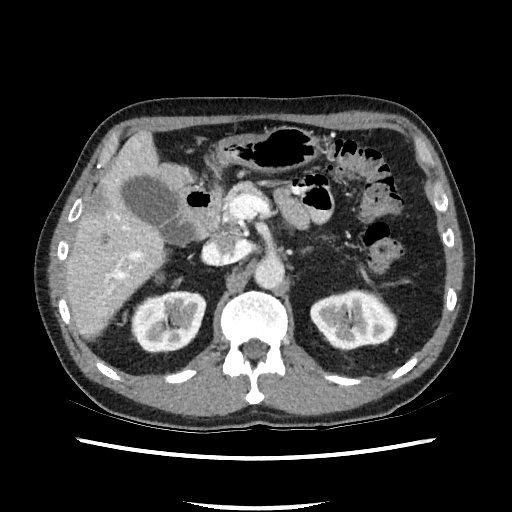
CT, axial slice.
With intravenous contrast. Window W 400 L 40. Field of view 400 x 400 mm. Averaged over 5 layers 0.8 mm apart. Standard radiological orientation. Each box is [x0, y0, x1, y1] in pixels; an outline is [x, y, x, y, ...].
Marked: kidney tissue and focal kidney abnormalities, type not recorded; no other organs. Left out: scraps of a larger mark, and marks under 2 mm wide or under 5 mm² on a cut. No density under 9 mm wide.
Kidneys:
Right kidney tissue: outline [168, 292, 196, 293, 204, 298, 206, 302, 206, 308, 205, 314, 202, 317, 200, 328, 198, 329, 198, 332, 195, 337, 190, 340, 187, 345, 180, 347, 177, 350, 165, 352, 147, 351, 137, 342, 136, 338, 134, 337, 132, 330, 133, 316, 136, 313, 138, 306, 147, 298, 163, 296], at the level of its upper pole. Left kidney tissue: outline [349, 291, 362, 291, 375, 294, 389, 308, 390, 311, 396, 317, 397, 324, 396, 329, 394, 330, 393, 334, 390, 336, 388, 340, 378, 344, 366, 344, 365, 346, 352, 349, 342, 349, 334, 347, 329, 342, 328, 339, 320, 332, 314, 322, 312, 321, 312, 305, 317, 301, 322, 300, 323, 298, 334, 296, 335, 294, 342, 294], cut through its upper pole.
The right kidney has a lesion of 10 mm, anterior part, at [154, 272, 166, 286]; on this cut it lies apart from the kidney tissue, which it reaches on other slices.
The left kidney shows no marked lesion here.